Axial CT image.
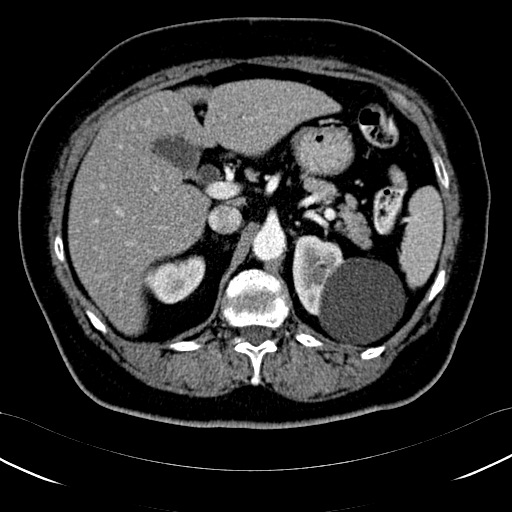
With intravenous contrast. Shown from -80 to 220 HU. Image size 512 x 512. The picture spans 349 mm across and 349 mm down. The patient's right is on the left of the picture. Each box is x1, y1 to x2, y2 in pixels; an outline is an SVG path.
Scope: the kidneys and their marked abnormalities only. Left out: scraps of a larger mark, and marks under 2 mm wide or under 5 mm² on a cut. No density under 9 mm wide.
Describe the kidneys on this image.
Right kidney tissue: x1=146 y1=255 x2=207 y2=306, cut through its upper pole. Left kidney tissue: outline M302 237H316L322 241L336 245L341 252V259L344 262L339 265L329 275L323 286L319 298L318 316L308 311L304 307L301 300L299 299L294 285V251L296 242L298 239Z.
| Finding | Site and notes | Size | Density | Location |
|---|---|---|---|---|
| focal abnormality, left kidney | - | 62 by 57 mm | average density 5 HU, near water density | outline M355 258L376 259L387 264L398 276L404 294L403 314L394 327L381 339L373 343L363 345L349 344L330 336L321 324L318 307L319 297L323 285L329 274L345 260Z |
The right kidney shows no marked focal abnormality here.